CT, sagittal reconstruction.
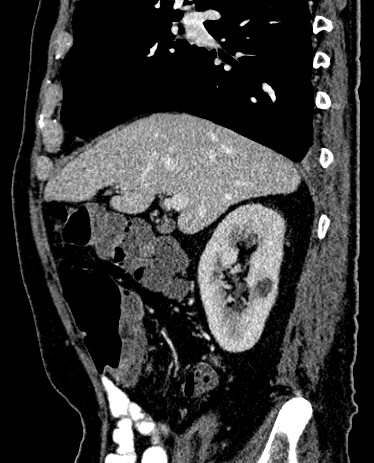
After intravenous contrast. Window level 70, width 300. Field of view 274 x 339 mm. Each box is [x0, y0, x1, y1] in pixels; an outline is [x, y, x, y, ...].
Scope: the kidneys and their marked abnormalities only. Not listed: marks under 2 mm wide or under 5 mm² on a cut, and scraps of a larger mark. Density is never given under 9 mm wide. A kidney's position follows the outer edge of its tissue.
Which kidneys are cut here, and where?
Right kidney tissue: outline [247, 204, 262, 204, 267, 208, 276, 211, 281, 216, 286, 225, 283, 235, 282, 262, 279, 270, 275, 303, 272, 306, 265, 320, 263, 331, 257, 343, 249, 350, 239, 353, 231, 353, 222, 348, 210, 330, 204, 304, 201, 299, 197, 272, 202, 254, 221, 222, 227, 215, 236, 208].
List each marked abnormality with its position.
- 16 x 15 mm abnormality of the right kidney, posterior middle third, at [250, 276, 274, 299]; average density 15 HU, darker than the nearby kidney tissue (about 130 HU).